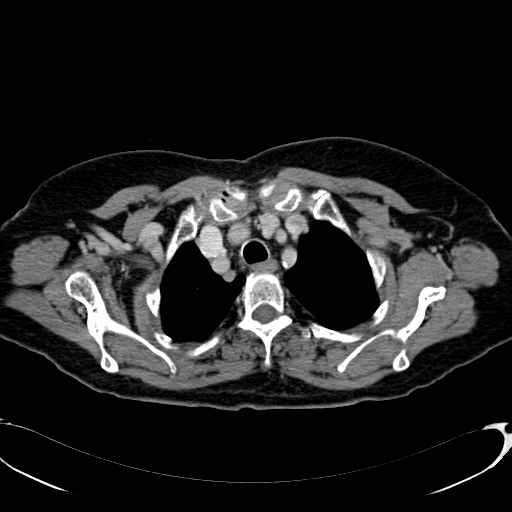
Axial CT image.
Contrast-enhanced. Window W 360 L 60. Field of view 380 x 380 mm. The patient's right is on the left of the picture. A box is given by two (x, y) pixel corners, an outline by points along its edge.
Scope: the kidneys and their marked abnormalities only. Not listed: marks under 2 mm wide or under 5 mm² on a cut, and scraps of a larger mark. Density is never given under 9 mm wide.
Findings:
The slice lies above the level of the kidneys, by about 23 cm; no kidney tissue is cut.